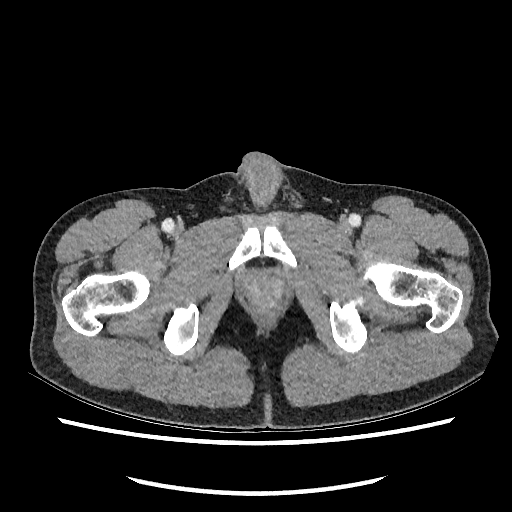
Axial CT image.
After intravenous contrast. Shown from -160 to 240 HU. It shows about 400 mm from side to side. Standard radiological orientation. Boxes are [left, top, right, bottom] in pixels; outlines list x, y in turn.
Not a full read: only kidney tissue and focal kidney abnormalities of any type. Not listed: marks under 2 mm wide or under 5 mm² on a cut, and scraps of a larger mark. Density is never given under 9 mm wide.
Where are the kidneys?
The slice lies below the level of the kidneys, by roughly 21 cm; no kidney tissue is cut.
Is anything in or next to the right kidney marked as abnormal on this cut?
No.
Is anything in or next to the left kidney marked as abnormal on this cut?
No.